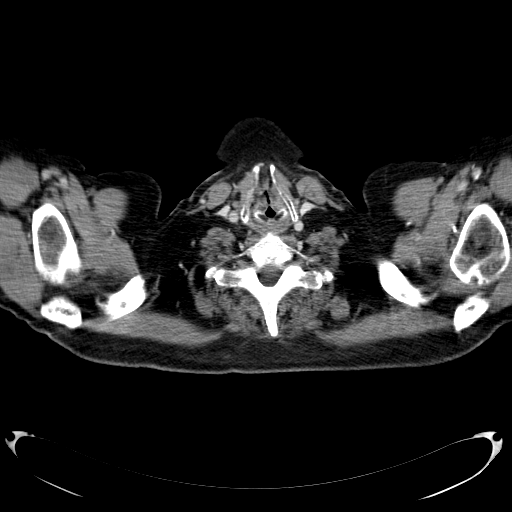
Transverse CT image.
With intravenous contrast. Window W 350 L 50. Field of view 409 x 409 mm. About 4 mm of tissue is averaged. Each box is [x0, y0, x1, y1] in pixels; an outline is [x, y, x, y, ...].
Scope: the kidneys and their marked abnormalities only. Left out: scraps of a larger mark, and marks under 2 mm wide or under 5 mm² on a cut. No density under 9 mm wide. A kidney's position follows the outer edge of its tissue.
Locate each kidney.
The slice lies above the level of the kidneys, by about 27 cm; no kidney tissue is cut.
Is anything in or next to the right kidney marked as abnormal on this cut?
No.
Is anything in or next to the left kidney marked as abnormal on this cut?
No.